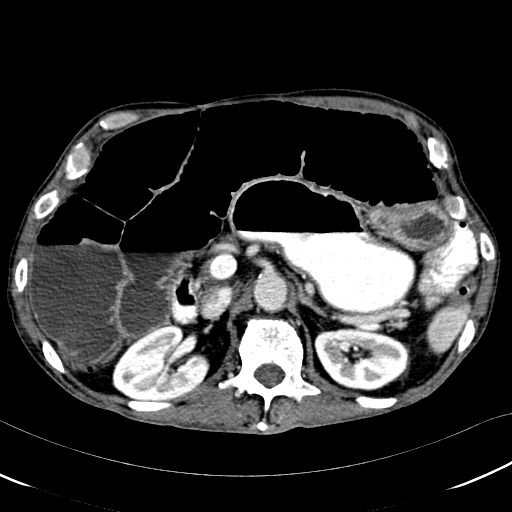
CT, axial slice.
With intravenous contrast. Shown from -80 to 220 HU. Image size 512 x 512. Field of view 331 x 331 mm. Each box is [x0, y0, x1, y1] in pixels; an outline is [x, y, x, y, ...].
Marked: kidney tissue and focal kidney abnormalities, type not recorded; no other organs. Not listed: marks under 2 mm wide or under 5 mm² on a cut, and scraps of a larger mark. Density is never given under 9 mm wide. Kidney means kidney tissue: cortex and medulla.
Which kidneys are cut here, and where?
Right kidney tissue: outline [165, 327, 180, 328, 182, 332, 182, 340, 177, 347, 164, 356, 163, 370, 166, 372, 174, 372, 182, 365, 185, 365, 193, 356, 201, 354, 207, 360, 208, 363, 204, 378, 196, 388, 184, 393, 181, 396, 162, 400, 144, 400, 133, 398, 131, 395, 126, 394, 114, 384, 114, 373, 116, 366, 129, 349, 142, 338, 154, 332, 157, 329], cut through its mid portion. Left kidney tissue: outline [342, 330, 360, 330, 377, 333, 401, 345, 407, 352, 407, 360, 402, 373, 390, 383, 387, 383, 374, 390, 355, 389, 339, 383, 323, 367, 318, 358, 317, 351, 315, 349, 315, 342, 316, 338, 318, 340, 322, 333, 332, 333, 334, 331, 340, 332].
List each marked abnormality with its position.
No focal abnormality is marked in either kidney on this image.